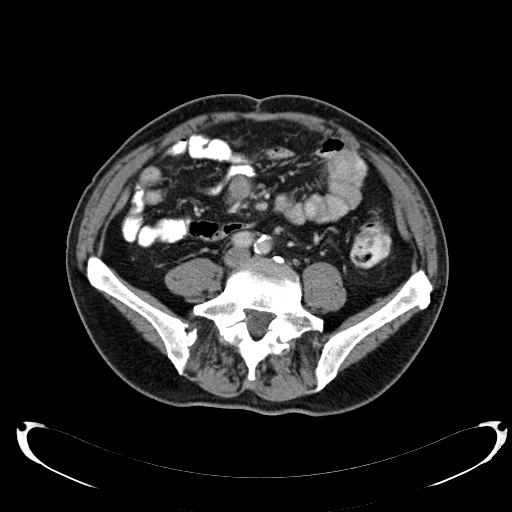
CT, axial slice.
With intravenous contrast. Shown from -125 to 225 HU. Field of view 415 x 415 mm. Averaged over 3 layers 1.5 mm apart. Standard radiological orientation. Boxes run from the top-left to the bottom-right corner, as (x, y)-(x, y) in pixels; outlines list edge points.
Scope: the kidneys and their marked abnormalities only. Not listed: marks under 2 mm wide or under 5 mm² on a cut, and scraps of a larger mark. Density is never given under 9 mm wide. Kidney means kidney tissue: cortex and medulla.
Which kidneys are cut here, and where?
This slice is about 3 cm below the level of the kidneys and shows no kidney.
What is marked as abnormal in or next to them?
None.